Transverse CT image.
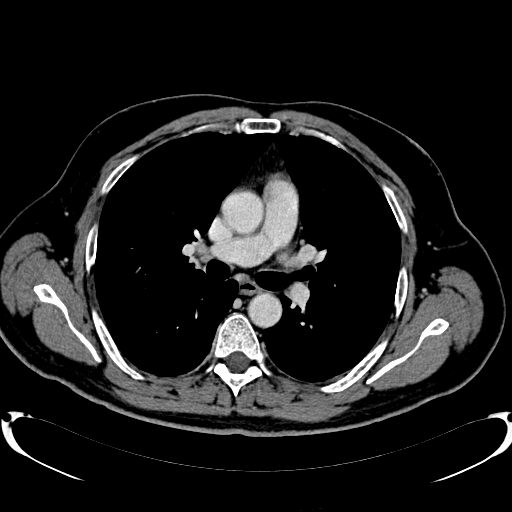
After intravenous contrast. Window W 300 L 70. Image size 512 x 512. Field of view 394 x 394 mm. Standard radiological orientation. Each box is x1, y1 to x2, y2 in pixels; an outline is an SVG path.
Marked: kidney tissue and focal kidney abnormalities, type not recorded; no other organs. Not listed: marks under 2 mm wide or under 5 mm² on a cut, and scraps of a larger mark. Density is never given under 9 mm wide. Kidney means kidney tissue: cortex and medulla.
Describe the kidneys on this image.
The slice lies above the level of the kidneys, by roughly 15 cm; no kidney tissue is cut.